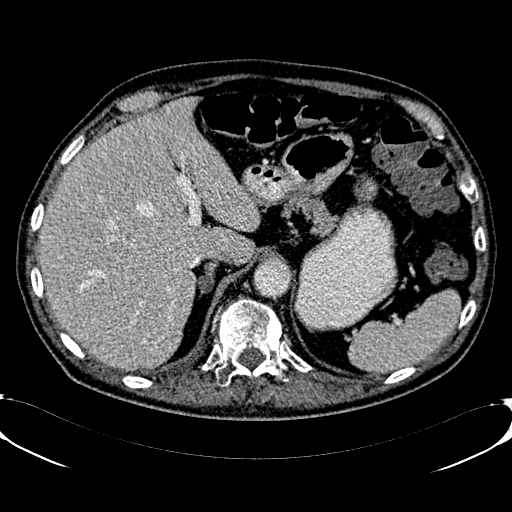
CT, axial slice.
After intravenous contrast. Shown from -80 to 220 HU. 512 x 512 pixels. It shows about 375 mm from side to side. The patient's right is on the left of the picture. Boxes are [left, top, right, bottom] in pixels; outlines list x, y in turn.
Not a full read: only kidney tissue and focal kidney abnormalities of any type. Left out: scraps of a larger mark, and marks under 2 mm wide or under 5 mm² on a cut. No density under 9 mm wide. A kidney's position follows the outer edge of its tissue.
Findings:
This slice is less than 3 cm above the level of the kidneys and shows no kidney.